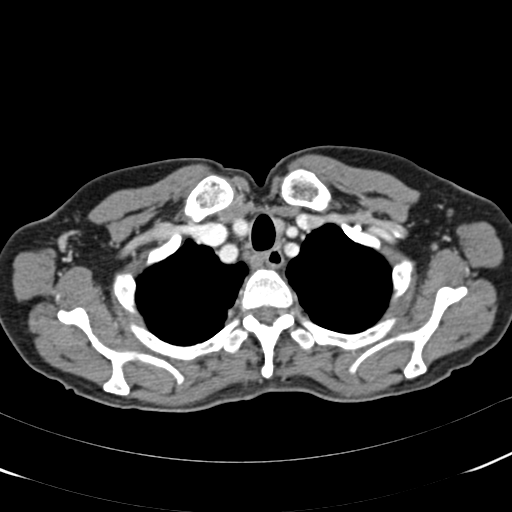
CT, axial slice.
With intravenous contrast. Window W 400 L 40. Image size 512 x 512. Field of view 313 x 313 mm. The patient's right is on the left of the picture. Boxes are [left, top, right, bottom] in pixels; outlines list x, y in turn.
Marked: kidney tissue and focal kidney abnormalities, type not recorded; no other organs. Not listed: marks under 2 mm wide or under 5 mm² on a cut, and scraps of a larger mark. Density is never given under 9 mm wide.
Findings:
No kidney is on this slice, which lies roughly 21 cm above the level of the kidneys.